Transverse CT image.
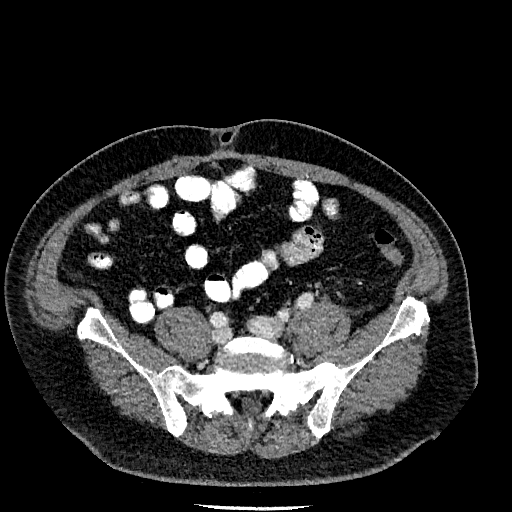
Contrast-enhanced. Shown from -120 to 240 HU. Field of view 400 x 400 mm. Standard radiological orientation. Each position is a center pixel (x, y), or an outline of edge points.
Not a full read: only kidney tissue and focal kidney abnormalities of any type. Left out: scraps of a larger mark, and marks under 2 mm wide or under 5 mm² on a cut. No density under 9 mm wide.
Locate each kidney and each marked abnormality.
The slice lies below the level of the kidney, by about 5 cm; no kidney tissue is cut.